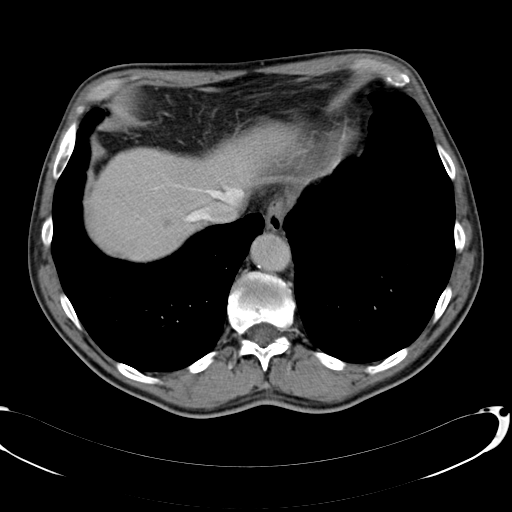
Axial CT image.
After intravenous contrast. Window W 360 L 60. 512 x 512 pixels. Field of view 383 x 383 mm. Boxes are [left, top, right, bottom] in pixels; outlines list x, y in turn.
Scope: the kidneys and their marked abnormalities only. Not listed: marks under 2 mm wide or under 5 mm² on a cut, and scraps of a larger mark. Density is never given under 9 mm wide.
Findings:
No kidney is on this slice, which lies about 5 cm above the level of the kidneys.